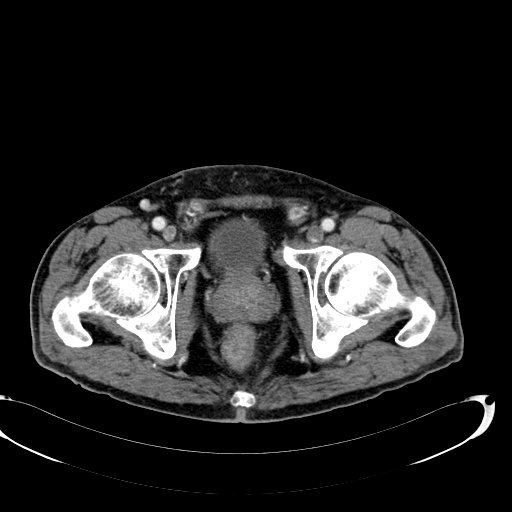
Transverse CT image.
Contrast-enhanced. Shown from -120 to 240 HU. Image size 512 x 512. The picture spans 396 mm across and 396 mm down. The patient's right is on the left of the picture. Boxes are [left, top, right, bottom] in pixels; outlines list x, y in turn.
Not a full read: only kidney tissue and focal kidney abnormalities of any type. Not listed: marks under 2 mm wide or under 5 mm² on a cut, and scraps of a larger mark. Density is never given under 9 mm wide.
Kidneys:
This slice is about 17 cm below the level of the kidney and shows no kidney.